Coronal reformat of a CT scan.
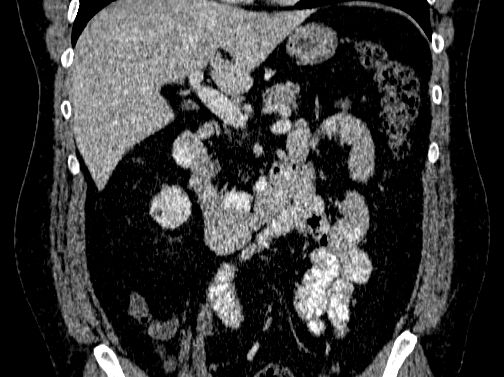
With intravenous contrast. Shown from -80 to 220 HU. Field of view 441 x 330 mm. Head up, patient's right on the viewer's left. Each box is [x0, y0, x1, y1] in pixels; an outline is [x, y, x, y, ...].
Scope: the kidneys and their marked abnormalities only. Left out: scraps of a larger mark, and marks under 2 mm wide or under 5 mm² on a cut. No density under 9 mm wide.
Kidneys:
Right kidney tissue: [149, 185, 192, 230]. No left kidney on this image.
| Finding | Site and notes | Size | Density | Location |
|---|---|---|---|---|
| focal lesion, right kidney | lateral part | 0.9 x 0.8 cm | - | [152, 207, 164, 217] |